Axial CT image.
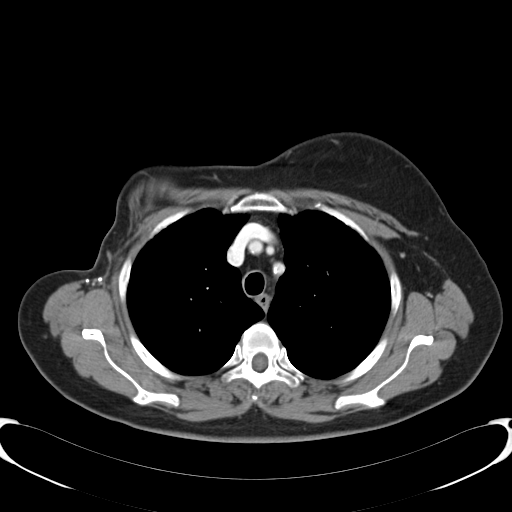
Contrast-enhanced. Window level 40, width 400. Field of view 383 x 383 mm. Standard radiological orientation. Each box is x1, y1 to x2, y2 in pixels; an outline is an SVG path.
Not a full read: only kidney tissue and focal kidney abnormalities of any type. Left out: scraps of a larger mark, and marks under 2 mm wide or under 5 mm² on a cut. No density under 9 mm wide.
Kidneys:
This slice is about 21 cm above the level of the kidneys and shows no kidney.